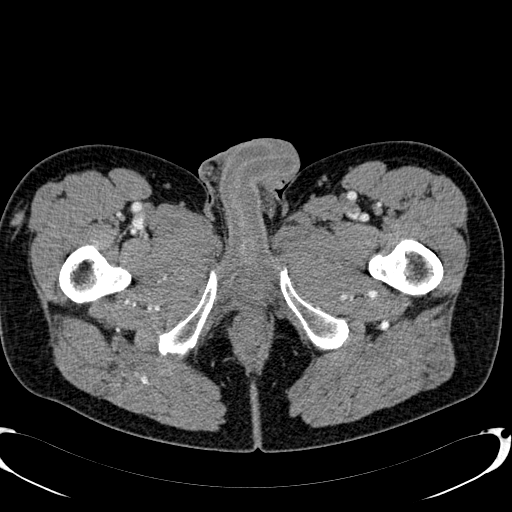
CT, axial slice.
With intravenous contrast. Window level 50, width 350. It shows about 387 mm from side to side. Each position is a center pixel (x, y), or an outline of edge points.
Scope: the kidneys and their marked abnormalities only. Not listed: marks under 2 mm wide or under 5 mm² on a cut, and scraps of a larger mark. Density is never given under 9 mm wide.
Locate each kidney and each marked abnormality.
This slice is roughly 29 cm below the level of the kidney and shows no kidney.